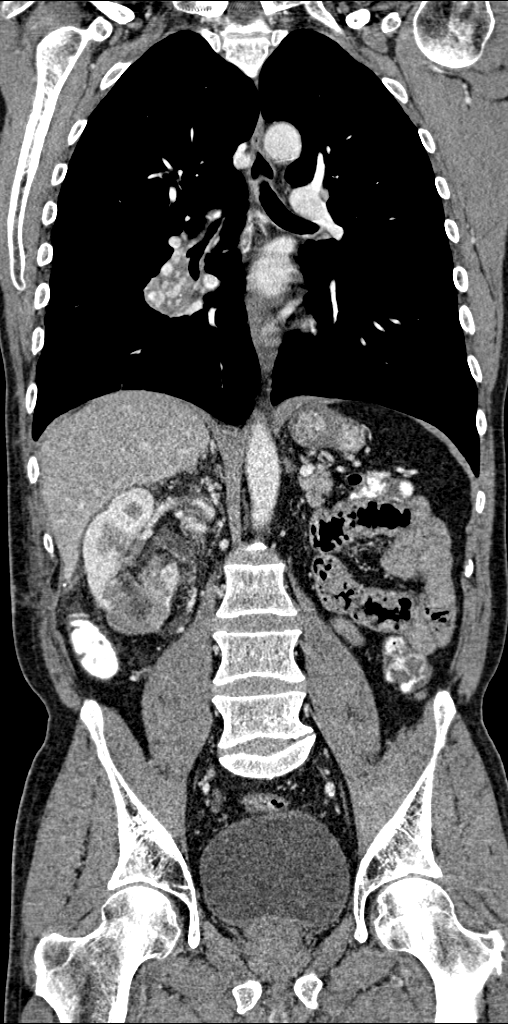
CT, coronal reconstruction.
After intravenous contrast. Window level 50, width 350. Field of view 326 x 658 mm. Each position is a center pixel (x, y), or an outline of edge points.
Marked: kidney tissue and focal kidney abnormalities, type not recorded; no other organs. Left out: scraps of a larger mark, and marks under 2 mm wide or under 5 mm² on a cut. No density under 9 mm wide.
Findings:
Right kidney tissue: in two parts, outline (132, 488) (143, 488) (147, 491) (153, 499) (153, 512) (151, 514) (150, 521) (137, 533) (136, 537) (141, 541) (141, 544) (135, 557) (132, 560) (128, 560) (121, 564) (117, 568) (117, 573) (119, 575) (127, 575) (133, 579) (140, 579) (143, 581) (144, 585) (138, 590) (130, 592) (123, 587) (120, 587) (118, 583) (109, 583) (107, 585) (107, 589) (104, 591) (104, 598) (112, 602) (111, 610) (107, 611) (104, 608) (100, 608) (98, 606) (91, 588) (88, 572) (88, 561) (85, 554) (86, 550) (84, 544) (86, 530) (93, 518) (100, 514) (116, 498) and outline (164, 564) (171, 565) (177, 573) (177, 583) (172, 593) (172, 596) (170, 600) (170, 611) (163, 605) (165, 597) (168, 594) (169, 592) (166, 588) (166, 585) (164, 581) (160, 577) (160, 573) (162, 572) (162, 566). The left kidney is not seen on this cut.
The right kidney has a lesion of 53 x 44 mm, medial part, outline (152, 559) (161, 560) (162, 573) (160, 576) (163, 578) (167, 585) (166, 587) (169, 590) (163, 603) (168, 610) (168, 616) (156, 631) (137, 635) (122, 634) (108, 624) (108, 618) (106, 613) (110, 610) (112, 604) (104, 599) (104, 589) (107, 587) (107, 583) (120, 583) (122, 587) (126, 588) (129, 591) (137, 590) (144, 584) (142, 580) (138, 575) (143, 572) (142, 568) (147, 566); attenuation near 60 HU, darker than the nearby kidney tissue (about 130 HU).